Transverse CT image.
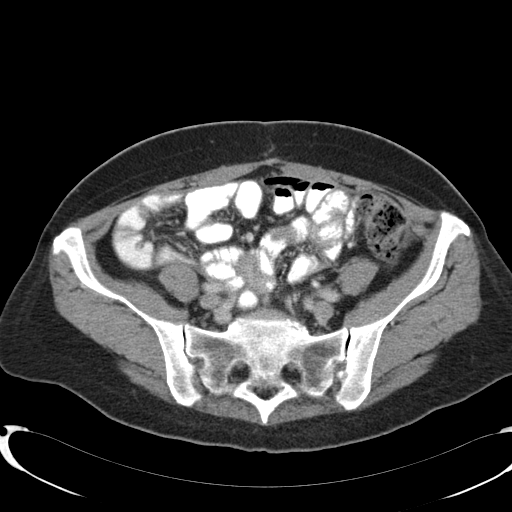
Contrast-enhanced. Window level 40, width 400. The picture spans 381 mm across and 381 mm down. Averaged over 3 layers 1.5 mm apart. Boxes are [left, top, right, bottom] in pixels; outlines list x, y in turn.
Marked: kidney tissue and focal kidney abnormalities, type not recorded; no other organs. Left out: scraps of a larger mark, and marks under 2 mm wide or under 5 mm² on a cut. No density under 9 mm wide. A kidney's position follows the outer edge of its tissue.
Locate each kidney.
The slice lies below the level of the kidneys, by about 6 cm; no kidney tissue is cut.
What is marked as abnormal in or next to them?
None.